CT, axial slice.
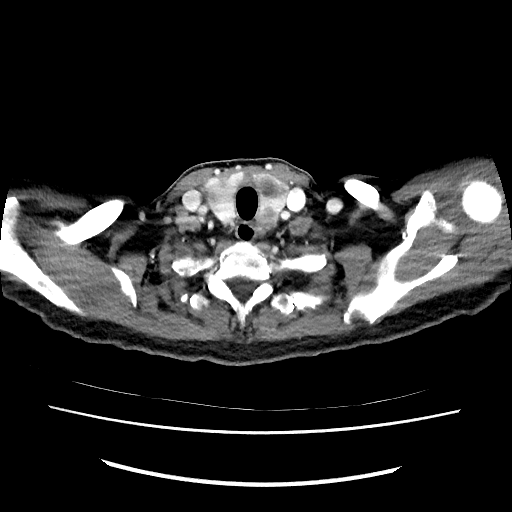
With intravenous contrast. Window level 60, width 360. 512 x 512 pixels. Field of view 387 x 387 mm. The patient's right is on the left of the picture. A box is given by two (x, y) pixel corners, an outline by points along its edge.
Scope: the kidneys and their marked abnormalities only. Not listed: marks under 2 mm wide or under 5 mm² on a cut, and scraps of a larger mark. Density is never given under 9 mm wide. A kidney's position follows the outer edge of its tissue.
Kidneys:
This slice is roughly 28 cm above the level of the kidney and shows no kidney.